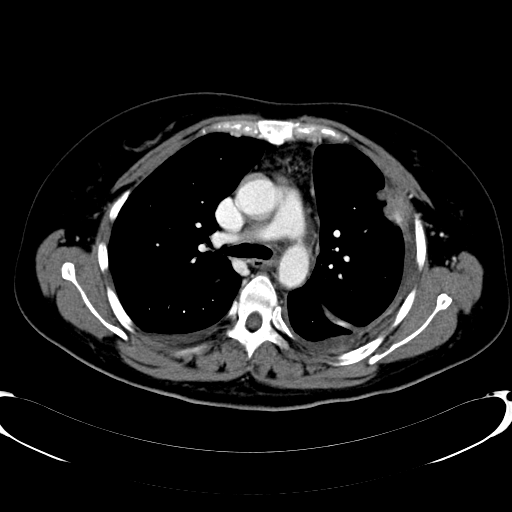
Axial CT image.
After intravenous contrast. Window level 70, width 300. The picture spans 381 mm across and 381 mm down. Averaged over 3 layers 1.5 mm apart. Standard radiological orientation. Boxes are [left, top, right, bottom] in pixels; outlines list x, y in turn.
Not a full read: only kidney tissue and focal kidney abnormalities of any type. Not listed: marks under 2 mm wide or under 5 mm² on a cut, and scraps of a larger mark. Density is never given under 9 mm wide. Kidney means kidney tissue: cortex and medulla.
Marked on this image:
The slice lies above the level of the kidneys, by roughly 13 cm; no kidney tissue is cut.